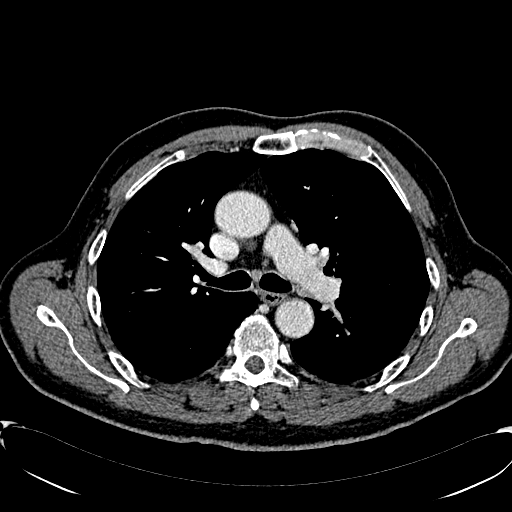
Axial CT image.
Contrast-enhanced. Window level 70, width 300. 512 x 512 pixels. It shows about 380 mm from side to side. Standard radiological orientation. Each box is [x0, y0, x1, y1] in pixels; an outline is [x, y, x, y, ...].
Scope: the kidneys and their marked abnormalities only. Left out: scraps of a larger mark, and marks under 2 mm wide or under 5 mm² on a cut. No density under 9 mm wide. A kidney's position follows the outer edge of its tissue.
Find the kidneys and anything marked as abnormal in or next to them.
No kidney is on this slice, which lies about 16 cm above the level of the kidney.